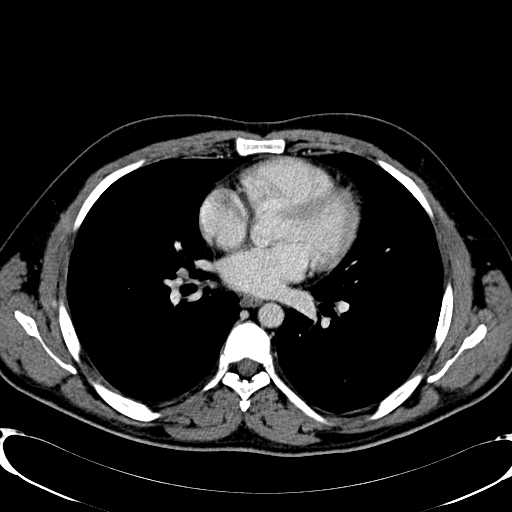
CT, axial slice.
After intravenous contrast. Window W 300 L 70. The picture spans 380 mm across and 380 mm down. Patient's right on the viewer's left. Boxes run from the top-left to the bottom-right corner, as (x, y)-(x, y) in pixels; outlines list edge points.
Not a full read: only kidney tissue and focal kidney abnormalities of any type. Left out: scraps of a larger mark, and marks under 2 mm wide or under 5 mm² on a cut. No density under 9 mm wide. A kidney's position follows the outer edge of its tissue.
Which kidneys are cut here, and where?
The slice lies above the level of the kidneys, by roughly 11 cm; no kidney tissue is cut.
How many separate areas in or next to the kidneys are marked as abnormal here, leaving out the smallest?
None.